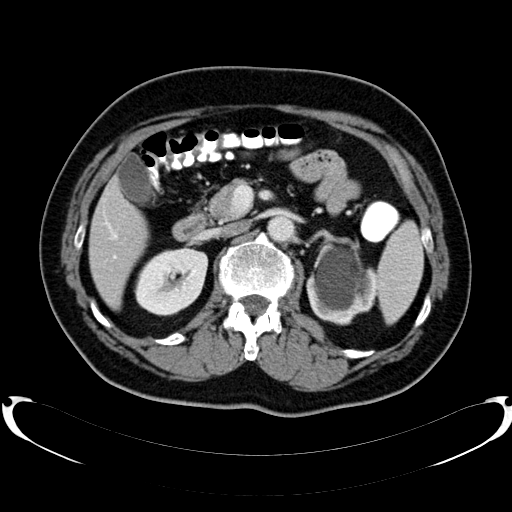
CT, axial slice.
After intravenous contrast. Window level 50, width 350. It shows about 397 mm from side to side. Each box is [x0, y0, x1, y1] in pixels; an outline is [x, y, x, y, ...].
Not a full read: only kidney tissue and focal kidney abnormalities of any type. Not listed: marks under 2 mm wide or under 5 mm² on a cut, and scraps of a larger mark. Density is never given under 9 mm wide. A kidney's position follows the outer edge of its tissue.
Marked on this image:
Right kidney [135, 247, 210, 318]; the slice crosses its upper third. Left kidney [304, 269, 378, 326].
No focal abnormality is marked in either kidney on this image.